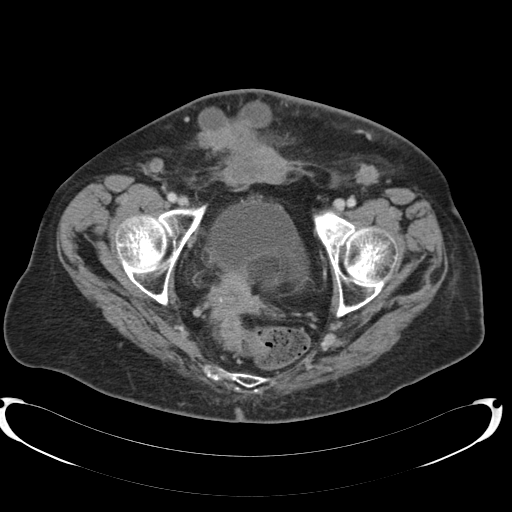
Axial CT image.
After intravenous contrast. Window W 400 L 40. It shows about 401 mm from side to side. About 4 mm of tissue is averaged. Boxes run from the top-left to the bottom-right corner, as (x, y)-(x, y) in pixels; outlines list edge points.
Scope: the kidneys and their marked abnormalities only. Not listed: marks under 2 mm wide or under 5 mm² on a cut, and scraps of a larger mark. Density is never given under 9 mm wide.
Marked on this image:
This slice is about 13 cm below the level of the kidneys and shows no kidney.